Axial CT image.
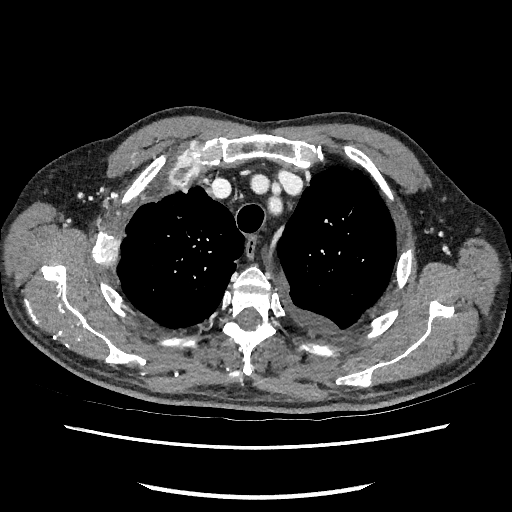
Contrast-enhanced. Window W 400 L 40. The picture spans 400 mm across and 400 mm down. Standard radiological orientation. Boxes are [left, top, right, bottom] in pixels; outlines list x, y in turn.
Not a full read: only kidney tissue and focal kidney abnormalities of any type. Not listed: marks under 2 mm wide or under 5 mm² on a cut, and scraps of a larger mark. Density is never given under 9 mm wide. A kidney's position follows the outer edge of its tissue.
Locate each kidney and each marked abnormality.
No kidney is on this slice, which lies roughly 20 cm above the level of the kidneys.